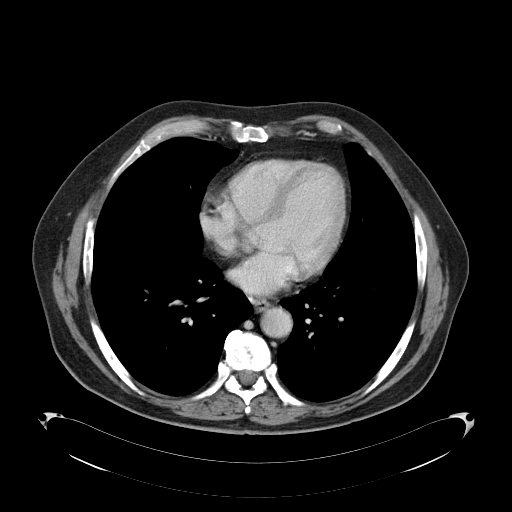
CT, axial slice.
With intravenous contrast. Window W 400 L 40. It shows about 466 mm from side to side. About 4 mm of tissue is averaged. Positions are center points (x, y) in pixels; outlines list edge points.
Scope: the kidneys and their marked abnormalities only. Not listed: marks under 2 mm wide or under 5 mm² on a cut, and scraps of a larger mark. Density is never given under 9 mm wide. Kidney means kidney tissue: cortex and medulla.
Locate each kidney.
This slice is roughly 14 cm above the level of the kidneys and shows no kidney.
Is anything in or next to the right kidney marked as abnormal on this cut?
No.
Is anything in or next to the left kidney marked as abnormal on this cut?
No.